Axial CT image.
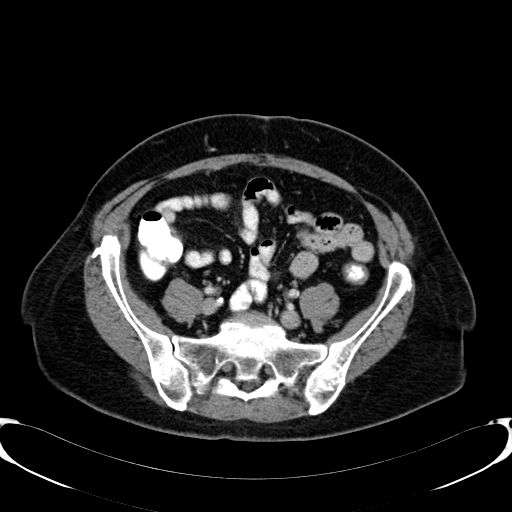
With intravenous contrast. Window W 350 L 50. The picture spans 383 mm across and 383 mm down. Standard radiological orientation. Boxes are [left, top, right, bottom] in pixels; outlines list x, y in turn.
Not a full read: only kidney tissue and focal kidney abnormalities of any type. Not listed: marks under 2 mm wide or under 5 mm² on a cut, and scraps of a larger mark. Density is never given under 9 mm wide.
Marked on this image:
This slice is roughly 6 cm below the level of the kidneys and shows no kidney.